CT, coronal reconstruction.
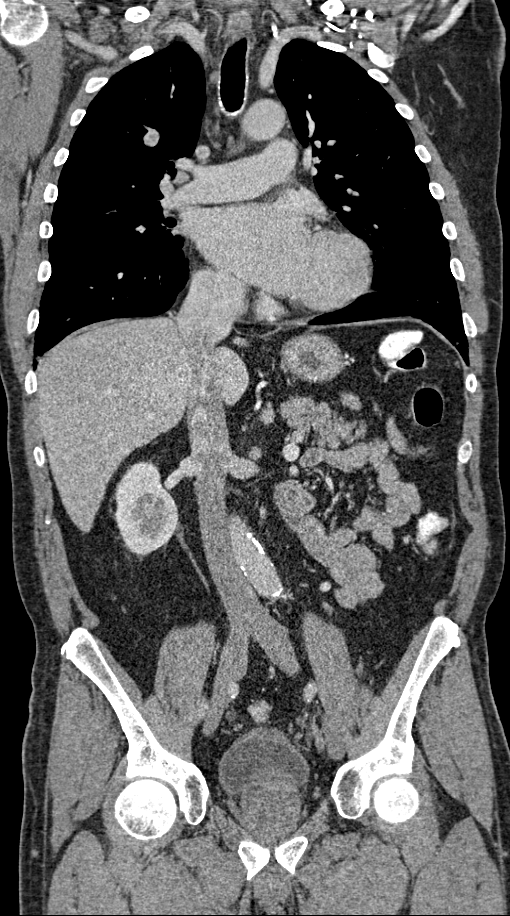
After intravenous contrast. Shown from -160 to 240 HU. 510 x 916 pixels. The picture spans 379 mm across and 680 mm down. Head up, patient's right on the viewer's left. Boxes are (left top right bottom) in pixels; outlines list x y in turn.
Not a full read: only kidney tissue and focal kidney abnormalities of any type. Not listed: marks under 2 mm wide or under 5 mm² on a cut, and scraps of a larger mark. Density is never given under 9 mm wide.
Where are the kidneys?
Right kidney tissue: outline (140 463 149 463 156 467 158 474 160 476 162 487 170 494 175 501 178 516 177 528 172 537 164 547 159 548 148 555 138 555 127 547 126 543 122 538 117 523 117 518 115 516 118 508 118 486 131 467). No left kidney on this image.
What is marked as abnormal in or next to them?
No focal abnormality is marked in the right kidney on this image.